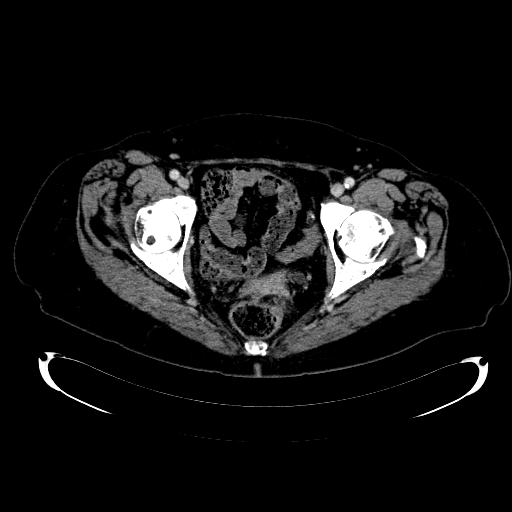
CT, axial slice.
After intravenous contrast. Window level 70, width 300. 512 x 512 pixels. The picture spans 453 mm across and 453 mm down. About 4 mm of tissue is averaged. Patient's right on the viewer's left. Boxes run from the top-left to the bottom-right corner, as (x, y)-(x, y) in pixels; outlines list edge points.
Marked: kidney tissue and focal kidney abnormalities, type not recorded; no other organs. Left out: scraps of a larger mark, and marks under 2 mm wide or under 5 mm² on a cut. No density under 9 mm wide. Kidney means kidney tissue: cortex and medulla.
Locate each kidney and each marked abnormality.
No kidney is on this slice, which lies roughly 15 cm below the level of the kidneys.